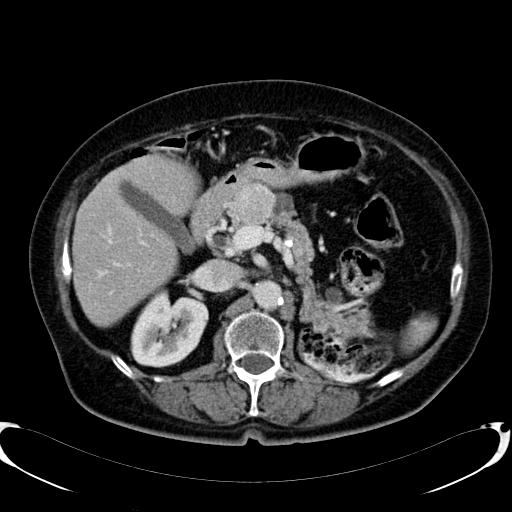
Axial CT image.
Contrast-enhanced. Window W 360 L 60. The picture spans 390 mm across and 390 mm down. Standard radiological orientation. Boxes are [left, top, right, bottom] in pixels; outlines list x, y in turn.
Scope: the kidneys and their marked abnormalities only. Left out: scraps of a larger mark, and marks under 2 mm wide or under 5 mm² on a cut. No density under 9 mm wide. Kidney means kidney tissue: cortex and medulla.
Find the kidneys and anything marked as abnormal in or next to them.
Right kidney [129, 289, 211, 368]. There is no left kidney.